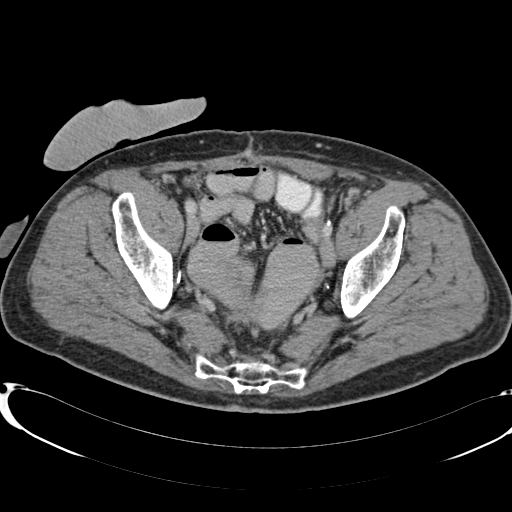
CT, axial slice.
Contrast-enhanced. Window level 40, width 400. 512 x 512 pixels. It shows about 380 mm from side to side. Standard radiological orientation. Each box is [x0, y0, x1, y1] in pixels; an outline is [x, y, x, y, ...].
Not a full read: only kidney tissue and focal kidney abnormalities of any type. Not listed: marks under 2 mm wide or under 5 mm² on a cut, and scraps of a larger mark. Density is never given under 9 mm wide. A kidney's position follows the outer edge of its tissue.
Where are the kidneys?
No kidney is on this slice, which lies roughly 10 cm below the level of the kidney.
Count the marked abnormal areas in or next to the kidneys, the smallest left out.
None.